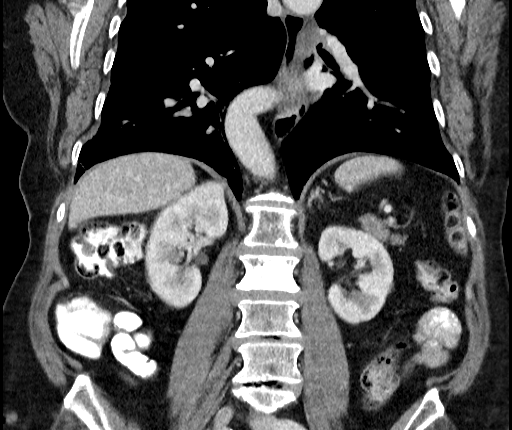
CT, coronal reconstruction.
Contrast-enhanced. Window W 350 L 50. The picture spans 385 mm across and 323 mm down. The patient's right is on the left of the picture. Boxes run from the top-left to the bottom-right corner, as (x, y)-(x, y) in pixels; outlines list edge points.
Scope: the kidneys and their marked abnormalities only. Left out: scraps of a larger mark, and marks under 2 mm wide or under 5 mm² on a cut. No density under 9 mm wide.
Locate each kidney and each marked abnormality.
Right kidney (143, 179)-(230, 309). Left kidney (317, 224)-(396, 326).
No focal abnormality is marked in either kidney on this image.